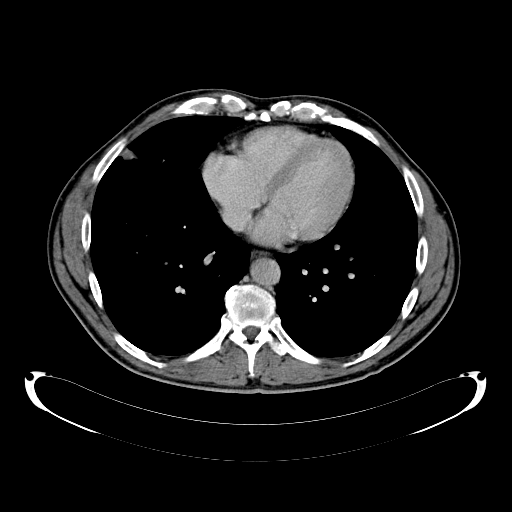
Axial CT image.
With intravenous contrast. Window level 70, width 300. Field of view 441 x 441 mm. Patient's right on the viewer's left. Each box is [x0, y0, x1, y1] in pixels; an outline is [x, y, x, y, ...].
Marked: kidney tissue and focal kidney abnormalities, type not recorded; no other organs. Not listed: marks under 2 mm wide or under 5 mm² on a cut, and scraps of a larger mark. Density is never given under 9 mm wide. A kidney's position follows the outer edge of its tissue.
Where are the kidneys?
This slice is about 9 cm above the level of the kidneys and shows no kidney.
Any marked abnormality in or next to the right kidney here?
No.
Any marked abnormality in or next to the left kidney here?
No.